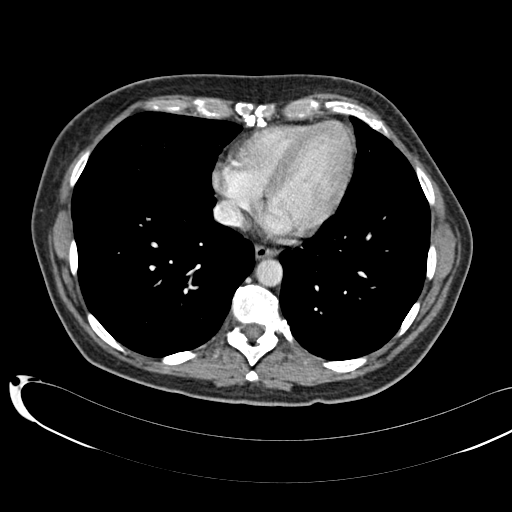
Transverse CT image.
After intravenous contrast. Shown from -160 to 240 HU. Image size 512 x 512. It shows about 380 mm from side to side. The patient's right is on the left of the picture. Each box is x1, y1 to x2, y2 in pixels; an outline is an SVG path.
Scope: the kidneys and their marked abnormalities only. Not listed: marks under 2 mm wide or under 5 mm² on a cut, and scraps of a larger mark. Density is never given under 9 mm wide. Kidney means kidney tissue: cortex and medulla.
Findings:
The slice lies above the level of the kidneys, by about 7 cm; no kidney tissue is cut.